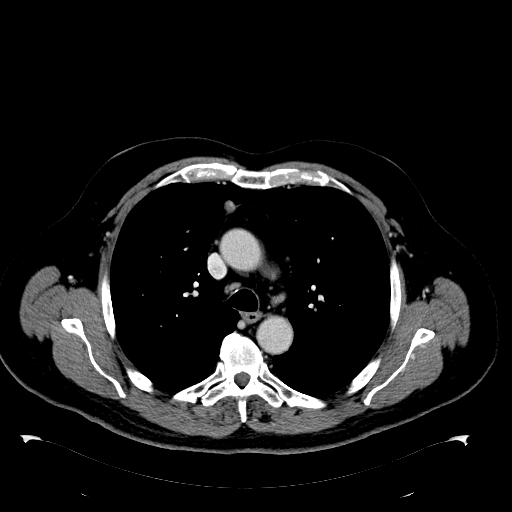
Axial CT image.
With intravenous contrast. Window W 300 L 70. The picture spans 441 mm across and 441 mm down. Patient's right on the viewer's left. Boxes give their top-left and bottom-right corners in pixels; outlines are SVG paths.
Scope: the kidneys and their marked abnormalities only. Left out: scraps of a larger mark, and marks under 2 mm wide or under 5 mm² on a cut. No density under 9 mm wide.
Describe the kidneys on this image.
This slice is roughly 15 cm above the level of the kidneys and shows no kidney.